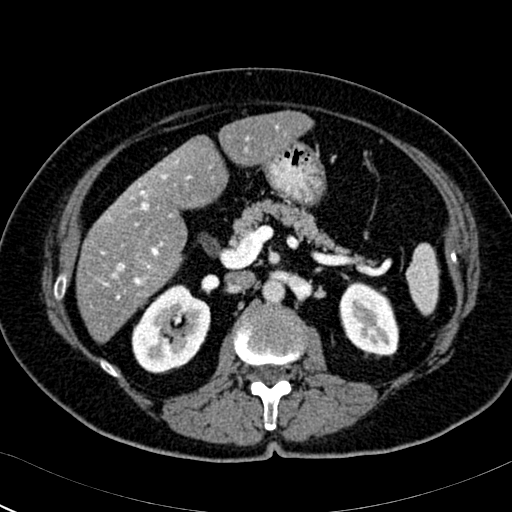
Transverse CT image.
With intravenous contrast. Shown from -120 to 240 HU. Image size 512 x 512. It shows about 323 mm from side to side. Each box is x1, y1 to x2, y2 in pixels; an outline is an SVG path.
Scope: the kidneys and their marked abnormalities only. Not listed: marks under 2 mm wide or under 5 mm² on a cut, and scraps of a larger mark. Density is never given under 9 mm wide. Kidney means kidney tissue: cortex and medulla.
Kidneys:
Right kidney tissue: outline M172 287H184L188 290L193 299L205 303L207 307H209L210 323L205 333L203 342H201L199 348L190 359L181 365L161 373L146 371L150 370L145 369L146 368L139 362L136 355L134 346L135 330L144 318L148 309Z. Left kidney tissue: outline M353 285H364L371 288L385 298L391 307L397 327V348L392 354L384 355L375 352L363 351L368 349L359 347L348 336L342 318L341 301L347 290Z; the slice crosses its upper pole.
No focal abnormality is marked in either kidney on this image.